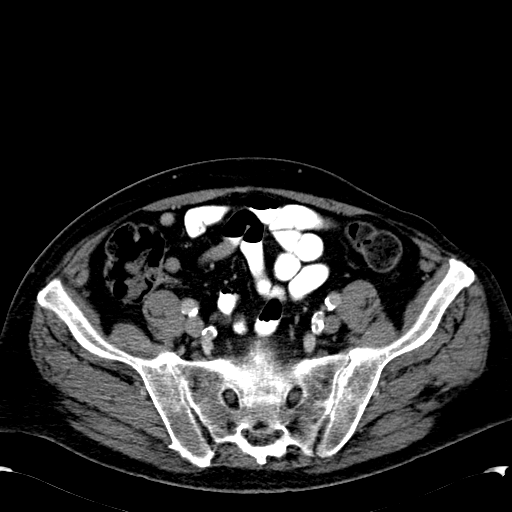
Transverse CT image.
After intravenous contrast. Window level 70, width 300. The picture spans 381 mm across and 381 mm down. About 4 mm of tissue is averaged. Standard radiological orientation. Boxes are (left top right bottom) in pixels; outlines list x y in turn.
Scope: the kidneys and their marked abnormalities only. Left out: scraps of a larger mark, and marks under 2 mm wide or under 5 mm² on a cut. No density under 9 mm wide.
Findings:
The slice lies below the level of the kidneys, by roughly 10 cm; no kidney tissue is cut.